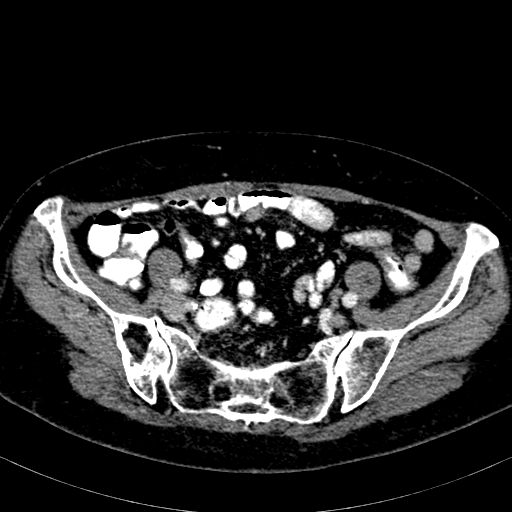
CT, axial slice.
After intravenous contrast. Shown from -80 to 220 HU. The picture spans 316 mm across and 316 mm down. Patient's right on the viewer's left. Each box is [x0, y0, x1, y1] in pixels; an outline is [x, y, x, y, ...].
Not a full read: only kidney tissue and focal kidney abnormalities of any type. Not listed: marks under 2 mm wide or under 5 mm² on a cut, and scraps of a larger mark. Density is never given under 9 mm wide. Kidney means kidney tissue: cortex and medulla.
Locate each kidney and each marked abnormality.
This slice is roughly 9 cm below the level of the kidneys and shows no kidney.